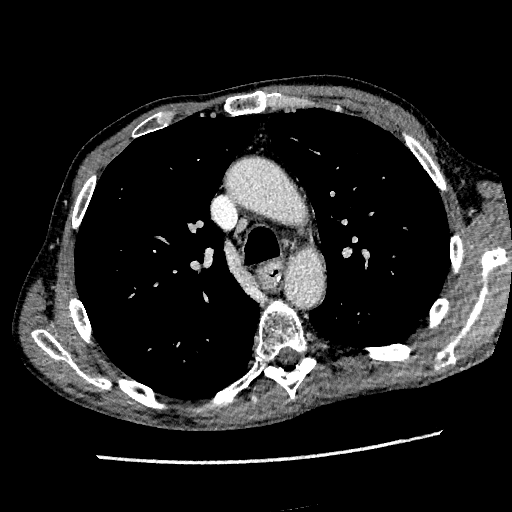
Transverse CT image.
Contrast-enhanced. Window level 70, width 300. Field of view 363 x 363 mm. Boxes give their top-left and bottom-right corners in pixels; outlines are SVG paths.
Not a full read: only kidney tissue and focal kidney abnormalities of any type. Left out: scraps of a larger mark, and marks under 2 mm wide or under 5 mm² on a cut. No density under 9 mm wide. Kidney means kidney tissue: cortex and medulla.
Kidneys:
No kidney is on this slice, which lies roughly 13 cm above the level of the kidneys.